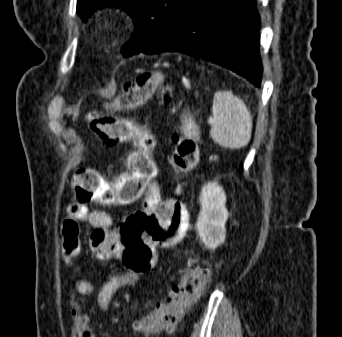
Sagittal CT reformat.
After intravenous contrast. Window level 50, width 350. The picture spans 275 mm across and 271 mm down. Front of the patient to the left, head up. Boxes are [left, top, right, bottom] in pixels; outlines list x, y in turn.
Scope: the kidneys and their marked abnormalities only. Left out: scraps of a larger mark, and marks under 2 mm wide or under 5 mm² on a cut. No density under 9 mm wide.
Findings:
The left renal parenchyma is at [193, 179, 231, 252].